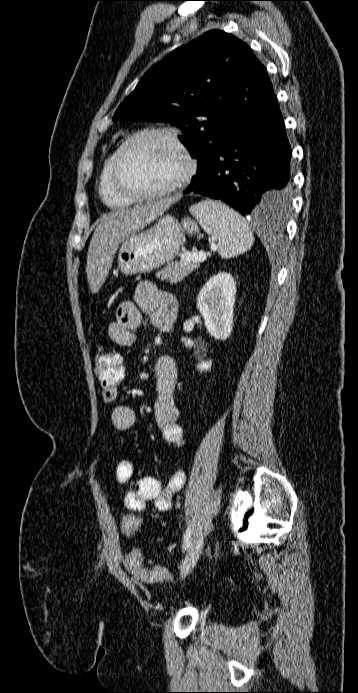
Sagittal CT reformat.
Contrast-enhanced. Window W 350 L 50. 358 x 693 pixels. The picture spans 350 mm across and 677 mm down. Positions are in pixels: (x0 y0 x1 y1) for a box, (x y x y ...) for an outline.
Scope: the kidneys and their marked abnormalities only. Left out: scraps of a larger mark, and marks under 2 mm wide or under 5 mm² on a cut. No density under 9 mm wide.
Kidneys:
Left kidney tissue: in two parts, outline (219 273 229 273 233 278 232 281 235 287 233 326 231 328 228 338 225 339 216 339 211 335 205 324 205 319 202 318 203 314 198 308 199 294 204 288 204 286 211 280 211 278) and (196 360 213 372).
No abnormality is recorded in the left kidney on this cut.